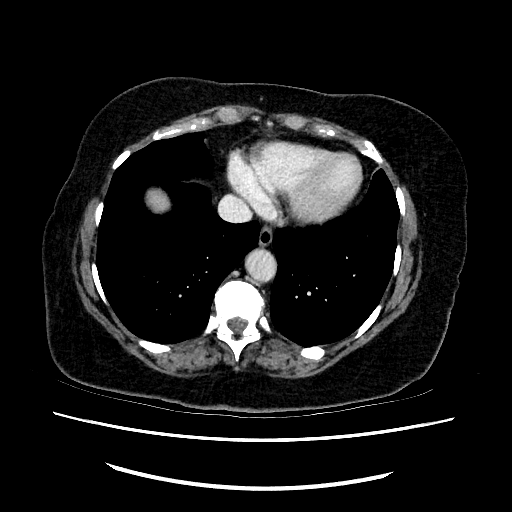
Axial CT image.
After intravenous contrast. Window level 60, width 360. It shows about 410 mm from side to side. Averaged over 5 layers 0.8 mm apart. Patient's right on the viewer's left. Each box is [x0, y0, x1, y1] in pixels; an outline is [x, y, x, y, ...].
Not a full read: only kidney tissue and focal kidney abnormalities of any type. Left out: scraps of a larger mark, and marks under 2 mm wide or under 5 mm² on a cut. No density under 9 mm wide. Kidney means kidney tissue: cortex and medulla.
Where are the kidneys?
The slice lies above the level of the kidneys, by about 6 cm; no kidney tissue is cut.
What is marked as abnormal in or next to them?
None.